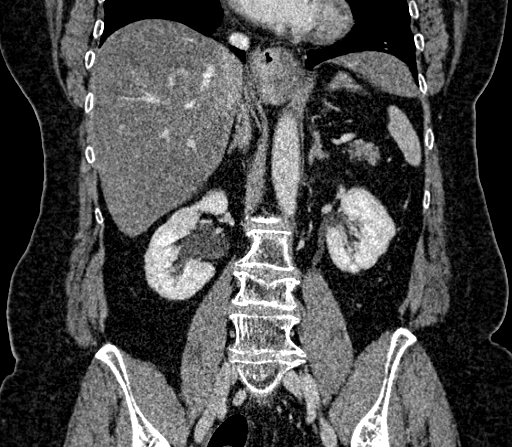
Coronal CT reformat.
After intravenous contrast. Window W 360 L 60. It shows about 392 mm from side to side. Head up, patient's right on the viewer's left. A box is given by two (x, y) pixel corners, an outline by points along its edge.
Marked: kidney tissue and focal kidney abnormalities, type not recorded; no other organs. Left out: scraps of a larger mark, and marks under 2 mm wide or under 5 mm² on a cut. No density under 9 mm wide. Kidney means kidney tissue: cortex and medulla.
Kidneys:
Right kidney tissue: in two parts, outline (191, 207) (195, 207) (197, 209) (197, 220) (192, 230) (185, 237) (178, 241) (174, 246) (171, 257) (171, 258) (174, 261) (171, 265) (171, 272) (181, 273) (185, 268) (186, 261) (189, 260) (200, 260) (206, 262) (213, 268) (213, 272) (212, 276) (208, 281) (191, 297) (183, 300) (171, 300) (167, 299) (159, 293) (153, 286) (149, 284) (146, 277) (146, 253) (149, 248) (150, 241) (156, 231) (175, 213) (184, 208) and outline (216, 192) (220, 192) (223, 194) (226, 198) (226, 209) (220, 215) (211, 216) (203, 210) (202, 208) (203, 200) (209, 194). Left kidney tissue: (325, 187)-(398, 275).
No lesion is recorded in either kidney on this cut.